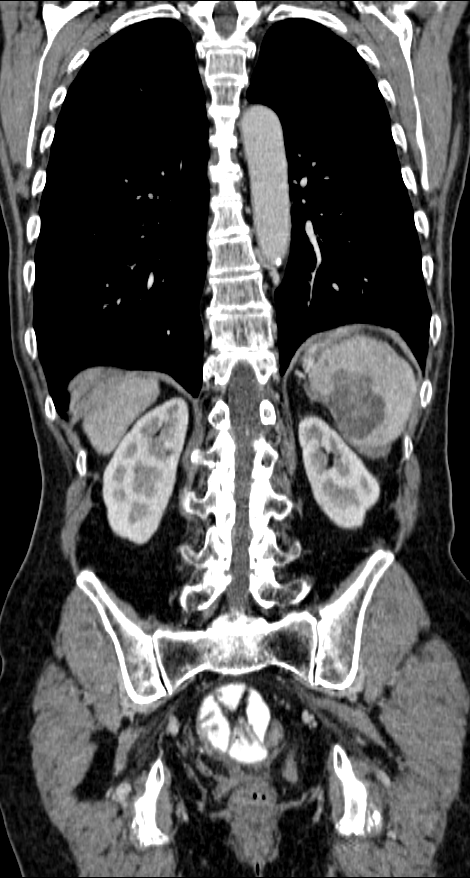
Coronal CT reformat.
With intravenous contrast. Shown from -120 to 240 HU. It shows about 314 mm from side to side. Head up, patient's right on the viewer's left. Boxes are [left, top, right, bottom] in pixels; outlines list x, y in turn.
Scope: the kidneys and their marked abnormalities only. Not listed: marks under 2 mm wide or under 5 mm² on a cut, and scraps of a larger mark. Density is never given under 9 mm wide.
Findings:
Right kidney [101, 395, 189, 545]. Left kidney [297, 416, 381, 530].
Right renal abnormality, at [165, 449, 173, 457]; smaller than 5 mm in this plane.
No abnormality is recorded in the left kidney on this cut.